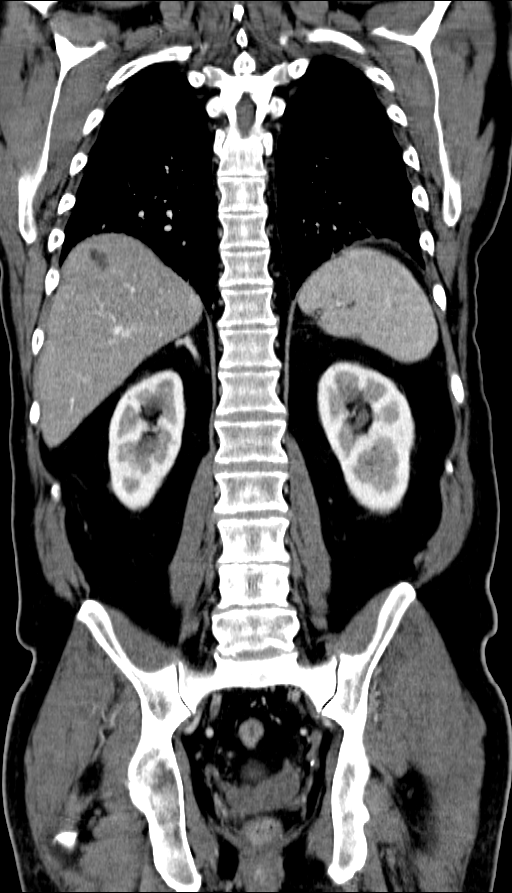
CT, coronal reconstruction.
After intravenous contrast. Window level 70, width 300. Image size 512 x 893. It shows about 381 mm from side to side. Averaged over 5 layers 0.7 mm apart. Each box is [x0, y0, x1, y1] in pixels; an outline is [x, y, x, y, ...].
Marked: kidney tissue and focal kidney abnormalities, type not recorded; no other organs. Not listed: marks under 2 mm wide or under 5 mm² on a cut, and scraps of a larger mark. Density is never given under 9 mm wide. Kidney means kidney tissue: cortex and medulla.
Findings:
Right kidney tissue: [106, 368, 187, 512]. The left renal parenchyma is at [316, 359, 416, 514].
No focal abnormality is recorded in the left kidney on this cut.